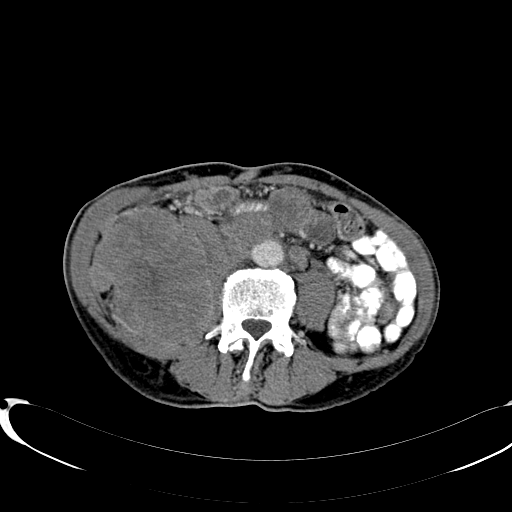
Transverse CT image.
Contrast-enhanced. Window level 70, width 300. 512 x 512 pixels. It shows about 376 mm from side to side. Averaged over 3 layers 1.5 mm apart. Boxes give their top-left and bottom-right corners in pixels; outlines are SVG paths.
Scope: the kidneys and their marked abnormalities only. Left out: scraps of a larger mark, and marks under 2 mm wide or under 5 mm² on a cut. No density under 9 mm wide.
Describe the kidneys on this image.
This slice is less than 3 cm below the level of the kidneys and shows no kidney.